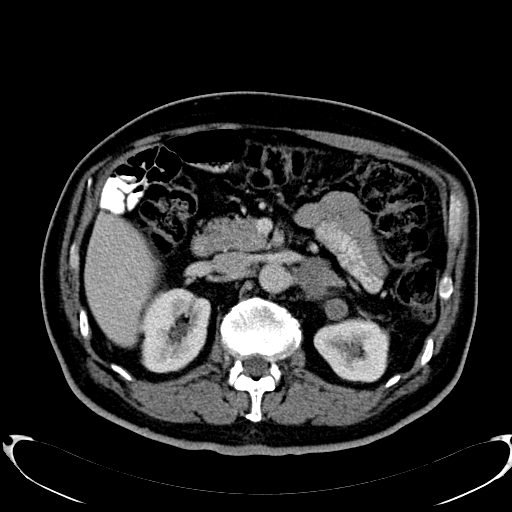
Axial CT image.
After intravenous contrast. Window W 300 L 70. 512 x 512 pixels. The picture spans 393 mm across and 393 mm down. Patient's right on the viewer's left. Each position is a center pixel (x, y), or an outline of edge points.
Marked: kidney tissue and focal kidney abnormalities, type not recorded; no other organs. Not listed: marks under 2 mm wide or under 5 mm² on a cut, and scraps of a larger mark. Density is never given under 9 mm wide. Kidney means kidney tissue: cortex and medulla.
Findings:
Right kidney tissue: outline (174, 289) (184, 289) (185, 291) (192, 293) (194, 296) (198, 298) (203, 298) (210, 305) (210, 317) (208, 318) (206, 328) (205, 343) (199, 350) (197, 356) (192, 361) (187, 363) (185, 366) (181, 367) (180, 369) (177, 369) (176, 371) (166, 371) (166, 373) (158, 373) (147, 369) (142, 362) (142, 345) (143, 340) (146, 336) (145, 332) (142, 328) (142, 322) (147, 307) (149, 306) (151, 301) (159, 293) (173, 291). Left kidney tissue: outline (347, 320) (366, 320) (367, 322) (373, 322) (378, 324) (386, 332) (388, 336) (388, 356) (386, 371) (384, 372) (382, 377) (376, 380) (375, 382) (360, 382) (359, 380) (349, 380) (339, 377) (332, 369) (330, 364) (324, 360) (322, 355) (315, 348) (314, 336) (320, 328) (331, 326) (332, 324) (346, 322), cut through its upper third.
No focal lesion is recorded in either kidney on this cut.